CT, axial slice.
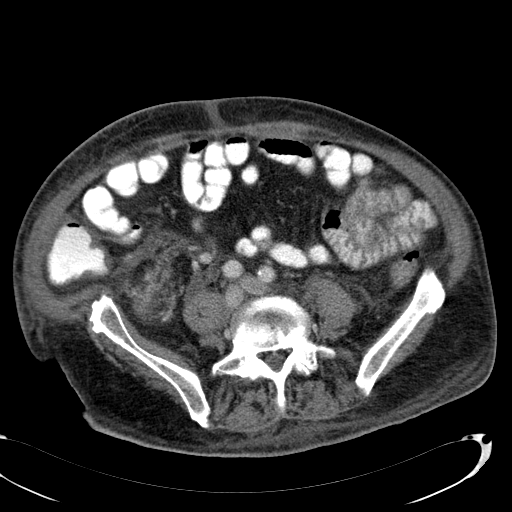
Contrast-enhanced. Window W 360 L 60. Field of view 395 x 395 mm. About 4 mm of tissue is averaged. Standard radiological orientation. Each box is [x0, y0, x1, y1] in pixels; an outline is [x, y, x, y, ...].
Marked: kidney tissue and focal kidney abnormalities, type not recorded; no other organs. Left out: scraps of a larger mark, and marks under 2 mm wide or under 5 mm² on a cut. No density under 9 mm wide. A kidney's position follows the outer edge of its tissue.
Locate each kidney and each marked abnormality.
Right kidney [161, 253, 175, 282]. The left kidney is not seen on this cut.
| Finding | Site and notes | Size | Density | Location |
|---|---|---|---|---|
| focal lesion, right kidney | - | 49 x 24 mm | about 25 HU inside | outline [160, 258, 163, 258, 169, 275, 162, 284, 162, 294, 156, 314, 149, 321, 134, 313, 131, 301, 137, 288, 151, 273, 154, 262] |